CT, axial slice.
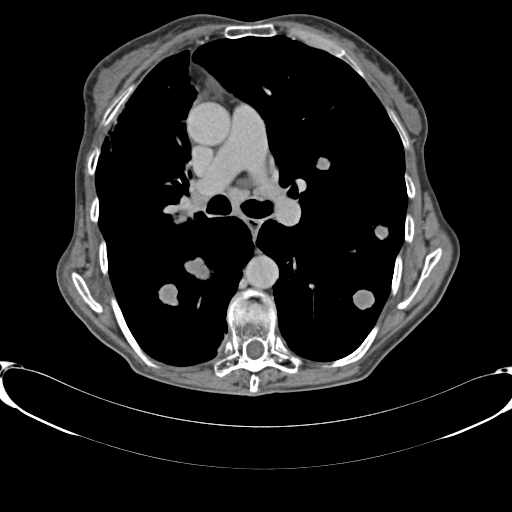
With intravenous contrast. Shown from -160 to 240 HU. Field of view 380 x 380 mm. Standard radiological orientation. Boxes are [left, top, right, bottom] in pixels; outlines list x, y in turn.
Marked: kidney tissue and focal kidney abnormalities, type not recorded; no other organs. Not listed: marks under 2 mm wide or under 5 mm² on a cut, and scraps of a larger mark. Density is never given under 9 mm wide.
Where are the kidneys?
The slice lies above the level of the kidneys, by about 10 cm; no kidney tissue is cut.
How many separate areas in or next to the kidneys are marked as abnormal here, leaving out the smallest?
None.